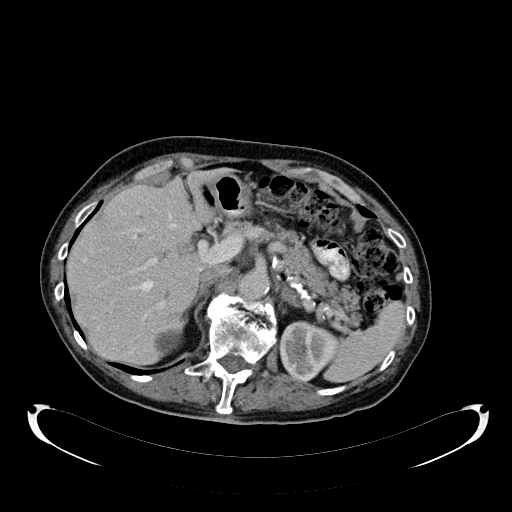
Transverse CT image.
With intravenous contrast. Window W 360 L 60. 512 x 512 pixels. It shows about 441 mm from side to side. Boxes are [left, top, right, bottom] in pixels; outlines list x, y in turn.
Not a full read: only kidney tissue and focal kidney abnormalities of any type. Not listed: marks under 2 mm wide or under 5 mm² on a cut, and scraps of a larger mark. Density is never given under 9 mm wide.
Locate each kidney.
Right kidney tissue: outline [178, 319, 182, 322, 182, 332, 176, 331, 170, 331, 168, 333, 165, 331, 160, 332, 166, 323], at the level of its upper pole. Left kidney tissue: outline [297, 322, 308, 323, 319, 327, 320, 329, 326, 330, 333, 334, 336, 341, 334, 356, 327, 363, 327, 365, 308, 382, 298, 381, 291, 376, 284, 368, 280, 356, 280, 341, 283, 331, 286, 329, 288, 325]; the slice crosses its upper pole.
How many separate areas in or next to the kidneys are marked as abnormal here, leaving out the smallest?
One.
- Lesion of the right kidney, 24 x 18 mm, outline [169, 331, 180, 332, 183, 335, 183, 341, 177, 349, 174, 350, 171, 353, 164, 353, 158, 350, 156, 340, 160, 336, 160, 334, 164, 333, 165, 334]; attenuation near 15 HU, darker than the nearby kidney tissue (about 105 HU).
No lesion is recorded in the left kidney on this cut.